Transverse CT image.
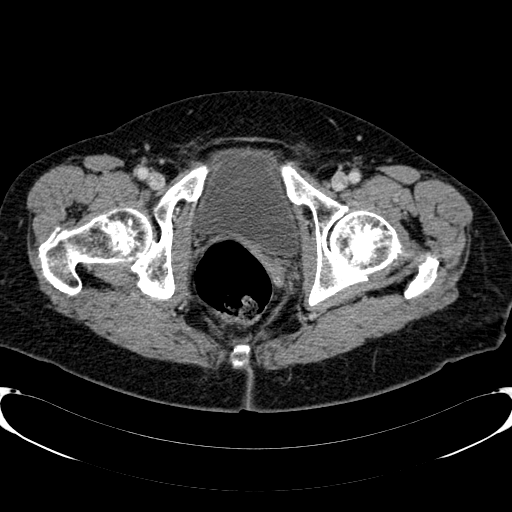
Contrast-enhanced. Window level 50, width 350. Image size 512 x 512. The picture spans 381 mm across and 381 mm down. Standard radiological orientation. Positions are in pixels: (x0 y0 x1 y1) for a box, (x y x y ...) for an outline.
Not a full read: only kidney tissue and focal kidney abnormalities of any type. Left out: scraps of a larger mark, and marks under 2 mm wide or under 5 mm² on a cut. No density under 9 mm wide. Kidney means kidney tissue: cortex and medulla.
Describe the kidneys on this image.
The slice lies below the level of the kidneys, by about 14 cm; no kidney tissue is cut.